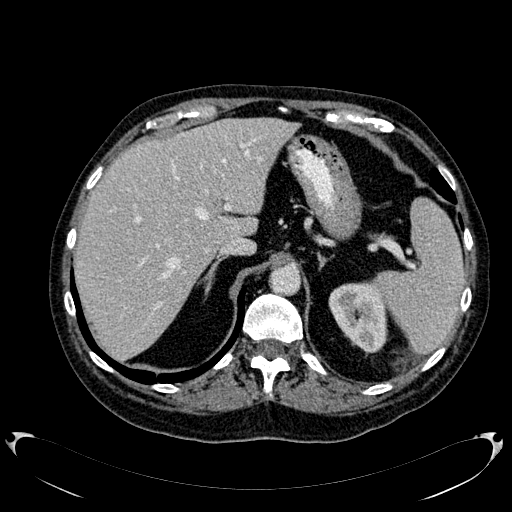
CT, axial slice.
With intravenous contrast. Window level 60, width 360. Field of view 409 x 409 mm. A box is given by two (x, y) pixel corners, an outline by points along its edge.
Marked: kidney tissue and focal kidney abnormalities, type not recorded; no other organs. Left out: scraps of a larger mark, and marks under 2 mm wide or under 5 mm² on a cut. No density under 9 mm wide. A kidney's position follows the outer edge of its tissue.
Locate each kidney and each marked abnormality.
The right kidney ends at about this level. Left kidney tissue: outline (363, 283) (369, 283) (375, 288) (379, 298) (383, 303) (384, 309) (386, 310) (386, 342) (378, 351) (373, 353) (367, 353) (363, 351) (344, 334) (343, 331) (339, 328) (337, 321) (335, 320) (332, 311) (329, 307) (329, 297) (333, 290) (346, 284).